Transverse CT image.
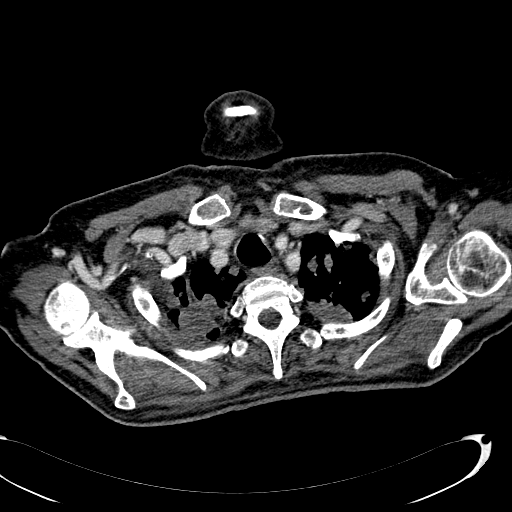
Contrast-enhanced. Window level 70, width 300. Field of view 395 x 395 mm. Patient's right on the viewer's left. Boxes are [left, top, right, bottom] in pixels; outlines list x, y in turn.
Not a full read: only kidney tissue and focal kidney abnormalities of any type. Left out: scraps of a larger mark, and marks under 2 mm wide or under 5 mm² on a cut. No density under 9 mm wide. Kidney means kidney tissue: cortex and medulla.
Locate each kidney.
This slice is roughly 23 cm above the level of the kidneys and shows no kidney.
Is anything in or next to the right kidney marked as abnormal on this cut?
No.
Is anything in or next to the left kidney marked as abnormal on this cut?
No.